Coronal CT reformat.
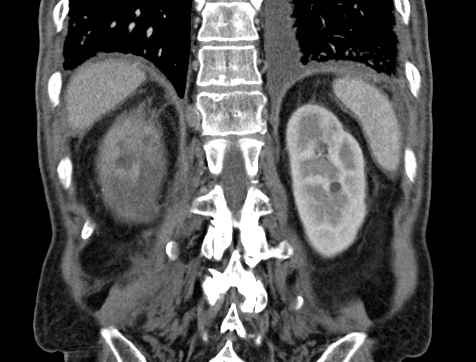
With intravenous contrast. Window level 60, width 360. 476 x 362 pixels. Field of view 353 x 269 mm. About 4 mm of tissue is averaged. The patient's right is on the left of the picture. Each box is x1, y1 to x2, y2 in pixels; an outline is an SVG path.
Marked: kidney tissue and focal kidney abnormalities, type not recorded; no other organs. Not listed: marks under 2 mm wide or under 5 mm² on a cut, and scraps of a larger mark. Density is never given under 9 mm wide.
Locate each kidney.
Right kidney tissue: outline M137 116H151L157 120L161 130L165 134L161 141V148L164 153L120 154L113 163V167L115 171L119 174L131 172L137 178L134 182L125 180H116L113 181L109 186L103 187L99 184L98 180L101 176L99 174L100 158L96 153L101 149V146L104 141L113 132L118 124L125 122L130 117Z. Left kidney x1=283 y1=102 x2=369 y2=259.
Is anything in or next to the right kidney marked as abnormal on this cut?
Yes. 56 x 44 mm focal abnormality of the right kidney, medial part, outline M141 153H163L166 155L165 164L155 175V176L159 178L156 191L157 195L155 198L156 211L151 221L147 223L130 222L117 211L116 203L113 197L109 193L104 191L113 180L121 179L131 182L134 181L137 179L130 172L125 174L116 173L113 169V162L119 154Z; mean about 30 HU.
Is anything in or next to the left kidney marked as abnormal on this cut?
Yes. Focal abnormality of the left kidney, mid portion, at x1=328 y1=185 x2=342 y2=193.